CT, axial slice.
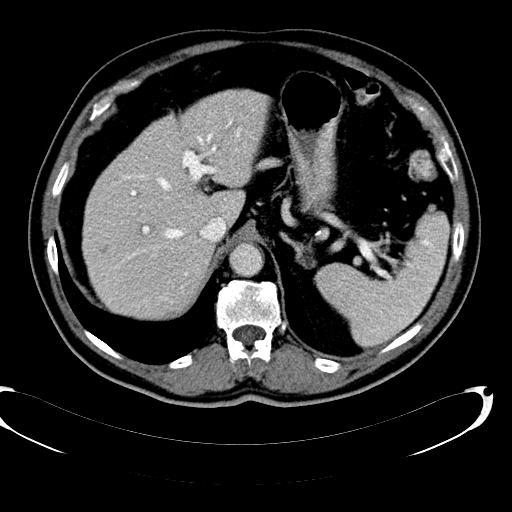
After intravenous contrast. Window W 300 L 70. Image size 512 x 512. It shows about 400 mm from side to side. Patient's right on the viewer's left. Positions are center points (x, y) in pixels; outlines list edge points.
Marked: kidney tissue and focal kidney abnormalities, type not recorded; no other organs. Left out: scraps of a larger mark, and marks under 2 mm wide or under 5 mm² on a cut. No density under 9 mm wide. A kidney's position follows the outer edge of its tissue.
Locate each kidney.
The slice lies above the level of the kidney, by roughly 3 cm; no kidney tissue is cut.
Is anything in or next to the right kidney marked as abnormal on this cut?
No.
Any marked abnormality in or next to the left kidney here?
No.